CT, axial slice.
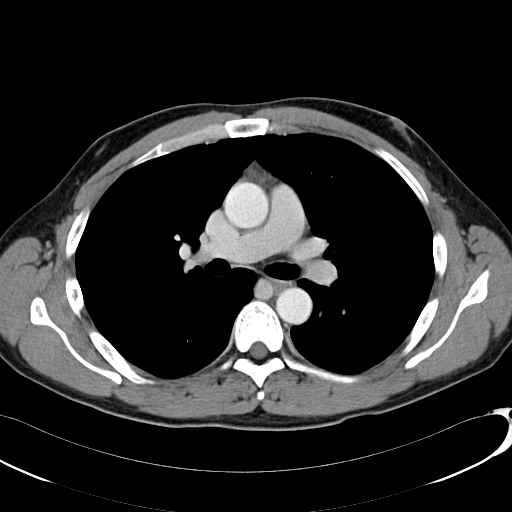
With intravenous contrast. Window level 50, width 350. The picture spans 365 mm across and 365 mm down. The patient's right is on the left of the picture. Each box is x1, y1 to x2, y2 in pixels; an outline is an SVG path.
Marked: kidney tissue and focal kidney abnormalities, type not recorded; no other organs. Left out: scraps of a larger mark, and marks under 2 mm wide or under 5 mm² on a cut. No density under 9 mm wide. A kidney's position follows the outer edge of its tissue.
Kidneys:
The slice lies above the level of the kidneys, by roughly 17 cm; no kidney tissue is cut.